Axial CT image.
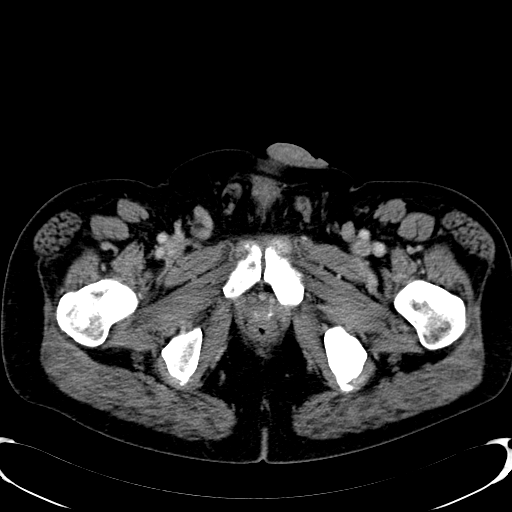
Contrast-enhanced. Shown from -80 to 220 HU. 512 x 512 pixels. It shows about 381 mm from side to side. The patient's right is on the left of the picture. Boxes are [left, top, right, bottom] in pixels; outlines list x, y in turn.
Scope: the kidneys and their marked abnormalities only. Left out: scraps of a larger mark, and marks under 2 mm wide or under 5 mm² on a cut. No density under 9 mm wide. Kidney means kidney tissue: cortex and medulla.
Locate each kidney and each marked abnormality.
The slice lies below the level of the kidneys, by about 21 cm; no kidney tissue is cut.